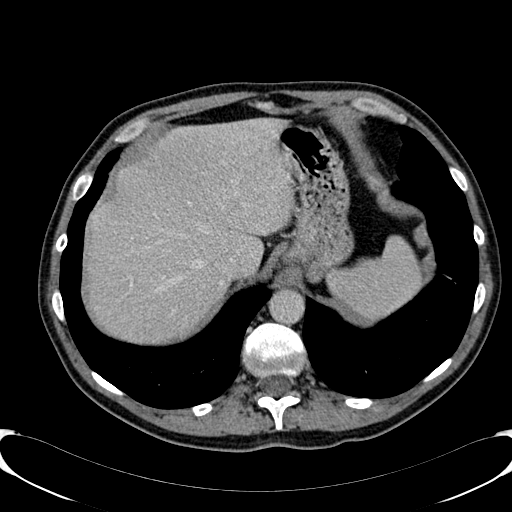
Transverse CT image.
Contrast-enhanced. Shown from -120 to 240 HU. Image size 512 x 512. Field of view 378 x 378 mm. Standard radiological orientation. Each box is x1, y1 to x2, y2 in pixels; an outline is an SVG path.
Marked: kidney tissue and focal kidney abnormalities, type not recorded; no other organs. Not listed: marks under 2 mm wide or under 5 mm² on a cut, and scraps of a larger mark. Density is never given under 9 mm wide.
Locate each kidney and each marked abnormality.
The slice lies above the level of the kidney, by about 4 cm; no kidney tissue is cut.